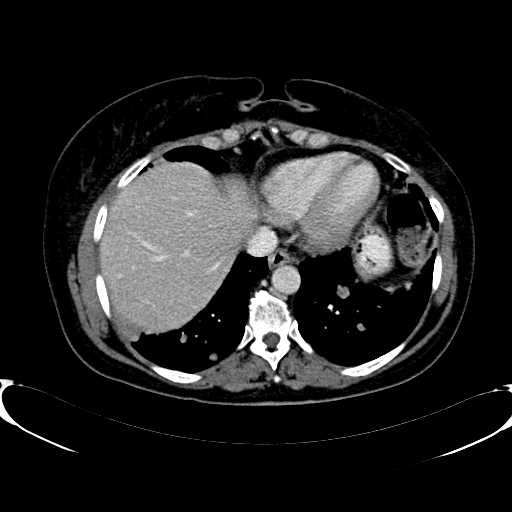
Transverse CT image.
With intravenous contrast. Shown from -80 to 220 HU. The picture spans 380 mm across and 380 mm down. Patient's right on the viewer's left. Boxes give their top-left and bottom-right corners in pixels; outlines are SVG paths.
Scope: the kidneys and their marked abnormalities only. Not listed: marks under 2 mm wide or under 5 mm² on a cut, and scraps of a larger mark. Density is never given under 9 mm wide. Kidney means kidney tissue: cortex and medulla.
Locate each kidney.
This slice is about 4 cm above the level of the kidneys and shows no kidney.
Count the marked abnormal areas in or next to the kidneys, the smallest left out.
None.